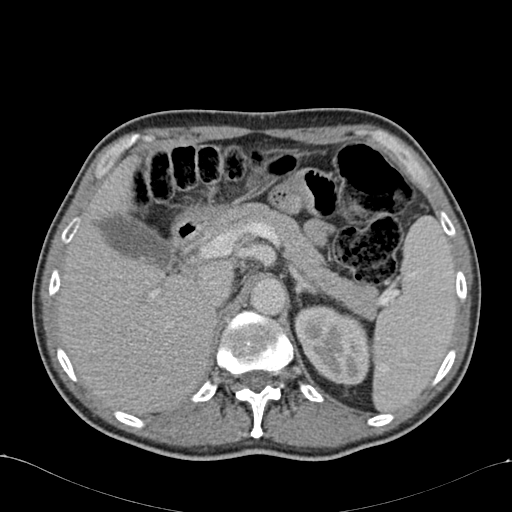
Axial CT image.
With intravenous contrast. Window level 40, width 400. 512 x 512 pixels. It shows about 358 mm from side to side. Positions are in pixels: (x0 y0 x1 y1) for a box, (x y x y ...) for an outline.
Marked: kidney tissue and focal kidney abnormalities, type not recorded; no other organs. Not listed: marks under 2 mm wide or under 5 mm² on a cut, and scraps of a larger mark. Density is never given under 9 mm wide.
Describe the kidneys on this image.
The right kidney is not seen on this cut. The left renal parenchyma is at (293 304 371 387), at the level of its upper third.
No focal abnormality is marked in the left kidney on this image.